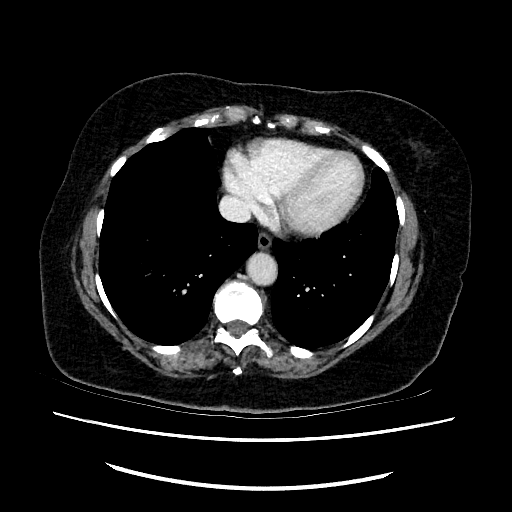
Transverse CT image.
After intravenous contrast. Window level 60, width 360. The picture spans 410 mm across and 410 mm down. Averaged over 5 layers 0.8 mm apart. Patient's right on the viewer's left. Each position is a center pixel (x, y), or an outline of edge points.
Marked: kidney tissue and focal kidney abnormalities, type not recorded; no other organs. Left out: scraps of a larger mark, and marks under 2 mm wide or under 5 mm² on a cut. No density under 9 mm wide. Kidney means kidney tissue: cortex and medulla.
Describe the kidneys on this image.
No kidney is on this slice, which lies roughly 6 cm above the level of the kidneys.